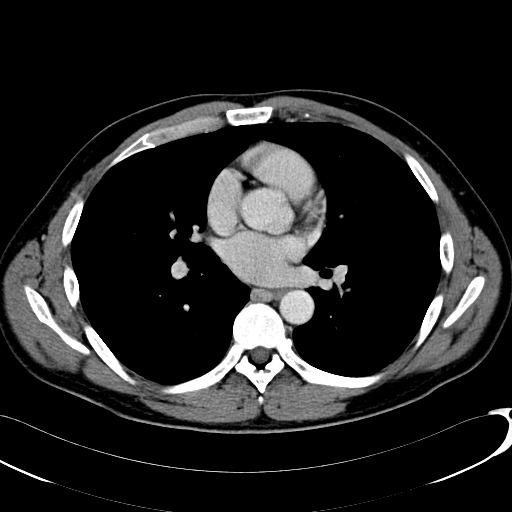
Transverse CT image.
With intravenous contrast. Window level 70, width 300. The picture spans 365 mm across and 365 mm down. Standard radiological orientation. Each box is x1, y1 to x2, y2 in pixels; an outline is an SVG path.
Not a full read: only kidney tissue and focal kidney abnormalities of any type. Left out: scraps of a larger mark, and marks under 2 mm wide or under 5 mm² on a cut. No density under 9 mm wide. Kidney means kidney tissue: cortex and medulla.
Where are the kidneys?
The slice lies above the level of the kidneys, by roughly 13 cm; no kidney tissue is cut.
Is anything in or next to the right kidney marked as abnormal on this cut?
No.
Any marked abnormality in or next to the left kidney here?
No.